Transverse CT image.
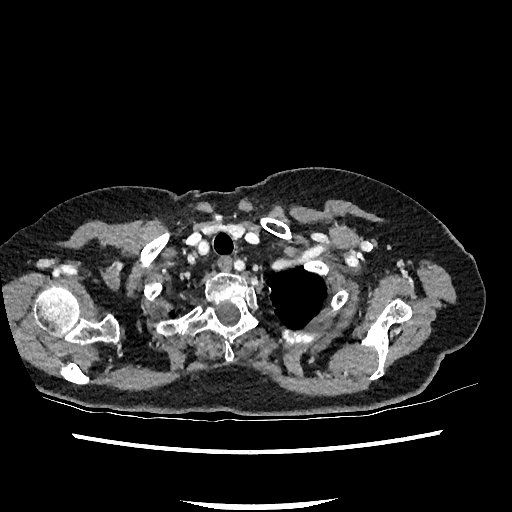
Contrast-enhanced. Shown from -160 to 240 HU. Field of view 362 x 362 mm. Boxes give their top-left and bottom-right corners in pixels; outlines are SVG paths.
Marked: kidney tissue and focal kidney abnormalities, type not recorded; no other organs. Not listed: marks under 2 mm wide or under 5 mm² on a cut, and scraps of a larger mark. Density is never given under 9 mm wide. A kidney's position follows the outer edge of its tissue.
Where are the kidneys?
This slice is roughly 26 cm above the level of the kidneys and shows no kidney.
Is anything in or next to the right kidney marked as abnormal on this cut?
No.
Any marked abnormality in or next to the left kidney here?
No.